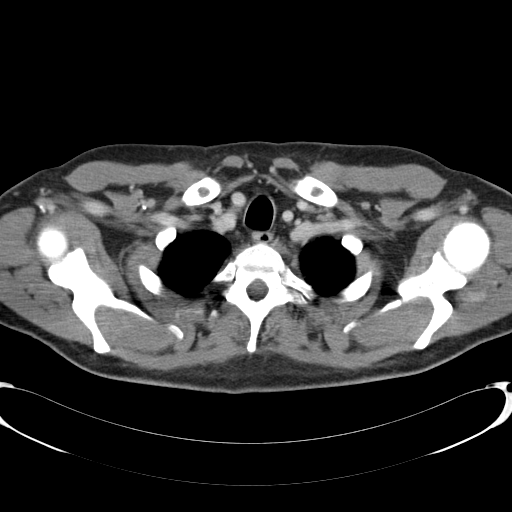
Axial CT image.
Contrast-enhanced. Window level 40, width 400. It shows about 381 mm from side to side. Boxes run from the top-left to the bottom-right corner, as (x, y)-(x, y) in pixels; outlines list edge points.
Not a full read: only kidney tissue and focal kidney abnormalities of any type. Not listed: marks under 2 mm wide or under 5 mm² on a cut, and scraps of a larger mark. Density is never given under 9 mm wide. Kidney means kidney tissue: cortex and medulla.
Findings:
No kidney is on this slice, which lies about 22 cm above the level of the kidneys.